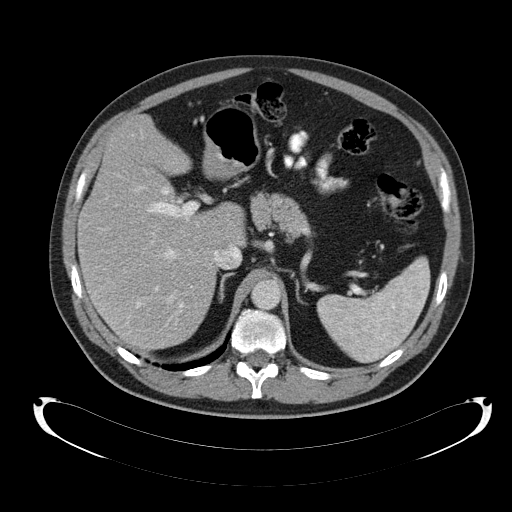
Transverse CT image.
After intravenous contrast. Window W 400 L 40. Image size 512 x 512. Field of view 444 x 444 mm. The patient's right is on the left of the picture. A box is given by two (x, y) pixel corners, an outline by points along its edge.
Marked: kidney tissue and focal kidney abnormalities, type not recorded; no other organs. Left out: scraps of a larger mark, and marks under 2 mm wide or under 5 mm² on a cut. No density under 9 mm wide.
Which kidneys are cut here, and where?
The slice lies above the level of the kidneys, by less than 3 cm; no kidney tissue is cut.
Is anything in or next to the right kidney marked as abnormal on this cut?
No.
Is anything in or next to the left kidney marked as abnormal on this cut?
No.